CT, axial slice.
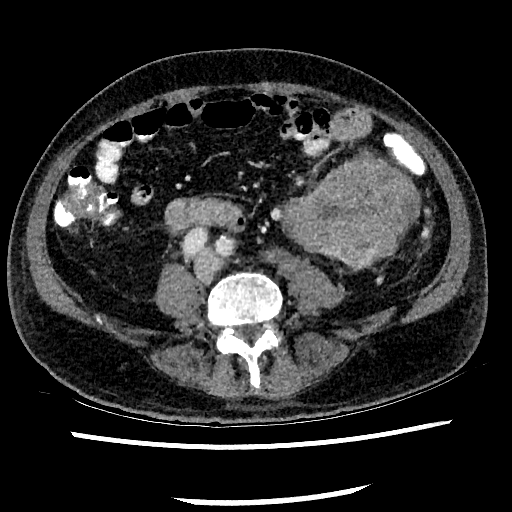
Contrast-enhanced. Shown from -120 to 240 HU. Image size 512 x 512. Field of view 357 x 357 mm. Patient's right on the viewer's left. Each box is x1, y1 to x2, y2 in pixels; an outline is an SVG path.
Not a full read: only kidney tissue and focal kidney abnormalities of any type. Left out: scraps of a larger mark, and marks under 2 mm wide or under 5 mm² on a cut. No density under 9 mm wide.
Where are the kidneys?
No right kidney on this image. No left kidney tissue is outlined on this cut, only the abnormality.
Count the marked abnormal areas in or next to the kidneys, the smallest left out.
One.
97 mm abnormality of the left kidney, outline M364 151L372 154L378 160L394 165L406 173L419 192L420 209L414 222L402 232L398 240L396 249L393 253L381 256L369 266L351 267L339 262L332 257L314 253L295 242L290 237L284 227L283 212L291 202L304 198L310 194L333 171Z; about 70 HU inside.